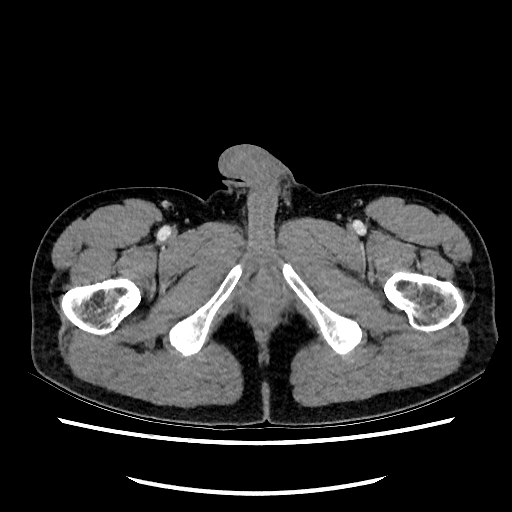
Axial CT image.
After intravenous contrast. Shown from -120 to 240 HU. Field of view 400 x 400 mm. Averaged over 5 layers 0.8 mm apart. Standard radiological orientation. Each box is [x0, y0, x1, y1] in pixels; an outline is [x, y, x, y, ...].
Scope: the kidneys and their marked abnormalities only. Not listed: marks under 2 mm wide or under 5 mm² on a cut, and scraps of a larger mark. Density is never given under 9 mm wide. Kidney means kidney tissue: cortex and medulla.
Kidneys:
This slice is roughly 23 cm below the level of the kidneys and shows no kidney.